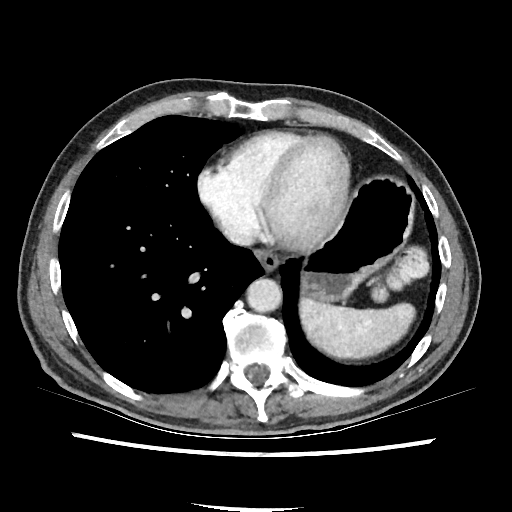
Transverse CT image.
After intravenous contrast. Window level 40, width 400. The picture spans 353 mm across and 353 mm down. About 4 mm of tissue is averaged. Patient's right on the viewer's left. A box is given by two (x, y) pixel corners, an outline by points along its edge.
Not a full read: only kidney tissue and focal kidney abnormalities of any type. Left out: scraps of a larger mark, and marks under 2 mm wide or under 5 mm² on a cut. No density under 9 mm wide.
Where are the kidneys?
The slice lies above the level of the kidneys, by about 5 cm; no kidney tissue is cut.
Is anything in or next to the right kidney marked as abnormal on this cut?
No.
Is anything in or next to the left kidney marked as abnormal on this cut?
No.